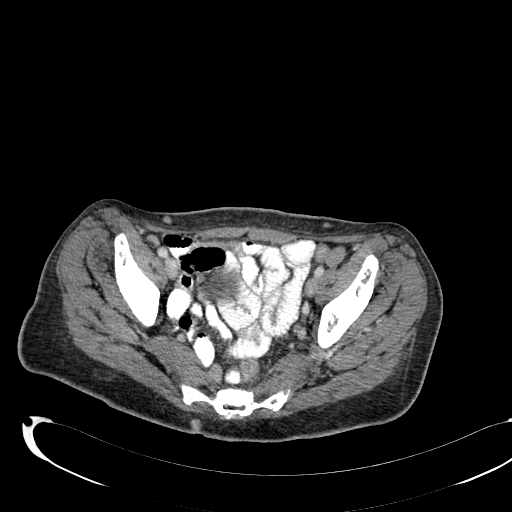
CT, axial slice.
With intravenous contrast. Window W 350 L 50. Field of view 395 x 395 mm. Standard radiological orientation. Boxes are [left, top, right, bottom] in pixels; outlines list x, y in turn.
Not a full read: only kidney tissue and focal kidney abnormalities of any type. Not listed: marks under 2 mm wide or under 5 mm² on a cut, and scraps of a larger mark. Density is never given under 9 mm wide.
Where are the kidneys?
This slice is roughly 9 cm below the level of the kidneys and shows no kidney.
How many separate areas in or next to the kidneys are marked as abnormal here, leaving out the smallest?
None.